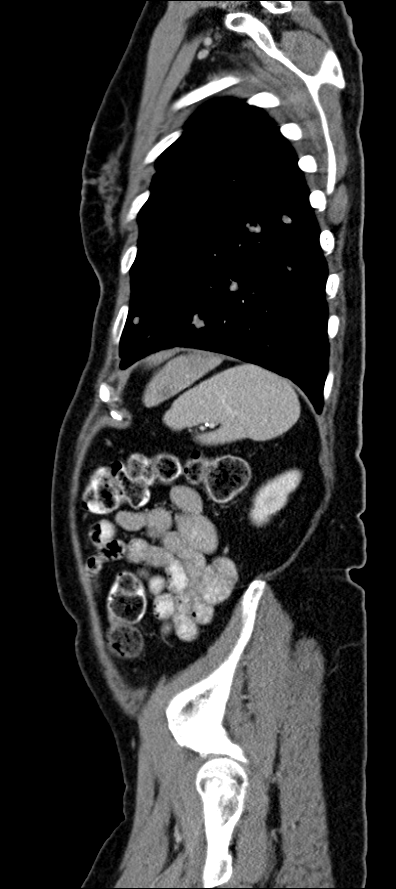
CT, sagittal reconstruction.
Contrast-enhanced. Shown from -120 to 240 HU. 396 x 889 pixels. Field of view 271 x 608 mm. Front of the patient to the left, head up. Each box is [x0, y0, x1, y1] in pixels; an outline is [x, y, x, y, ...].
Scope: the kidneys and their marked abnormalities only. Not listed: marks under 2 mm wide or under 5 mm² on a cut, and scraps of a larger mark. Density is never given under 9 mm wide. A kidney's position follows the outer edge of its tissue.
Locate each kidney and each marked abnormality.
Left kidney [251, 469, 303, 523].
No focal abnormality is marked in the left kidney on this image.